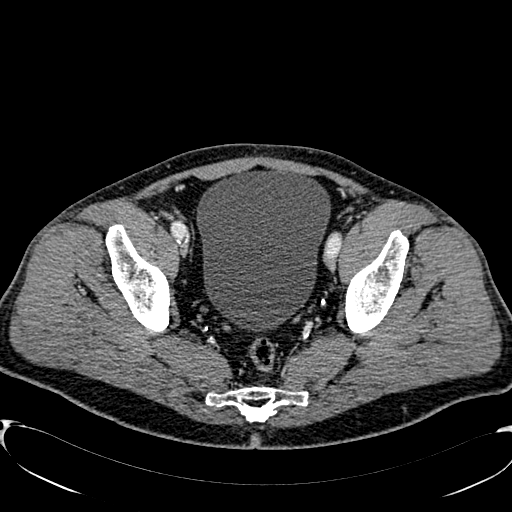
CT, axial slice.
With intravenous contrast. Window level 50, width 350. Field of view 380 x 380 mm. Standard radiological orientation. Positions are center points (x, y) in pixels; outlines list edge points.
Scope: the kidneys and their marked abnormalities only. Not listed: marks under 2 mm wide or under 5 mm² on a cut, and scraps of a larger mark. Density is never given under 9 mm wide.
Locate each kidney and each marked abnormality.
This slice is about 14 cm below the level of the kidney and shows no kidney.